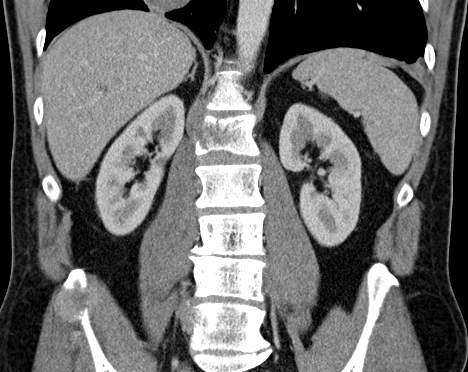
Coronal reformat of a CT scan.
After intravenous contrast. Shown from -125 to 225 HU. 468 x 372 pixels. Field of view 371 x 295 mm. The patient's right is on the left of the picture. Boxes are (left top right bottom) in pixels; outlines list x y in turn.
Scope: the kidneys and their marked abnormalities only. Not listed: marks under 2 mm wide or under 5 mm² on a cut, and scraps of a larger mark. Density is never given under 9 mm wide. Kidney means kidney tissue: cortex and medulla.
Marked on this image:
The right renal parenchyma is at (93 93 187 237). The left renal parenchyma is at (277 101 364 248).
The right kidney shows no marked lesion here.